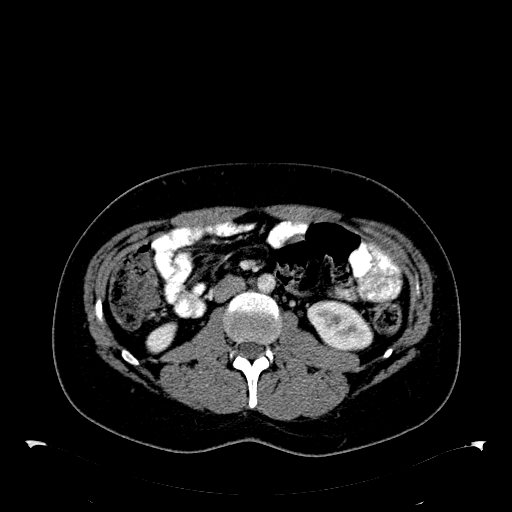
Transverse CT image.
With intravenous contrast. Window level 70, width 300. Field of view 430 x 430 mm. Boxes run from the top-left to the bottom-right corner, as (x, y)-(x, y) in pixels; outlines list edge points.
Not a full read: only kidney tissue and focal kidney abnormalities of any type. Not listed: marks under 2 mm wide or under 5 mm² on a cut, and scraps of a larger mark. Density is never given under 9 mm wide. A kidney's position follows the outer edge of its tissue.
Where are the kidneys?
The right renal parenchyma is at (144, 319)-(179, 356), at the level of its lower pole. Left kidney tissue: (305, 299)-(376, 353); the slice crosses its lower pole.
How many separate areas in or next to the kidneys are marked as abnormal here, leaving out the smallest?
None.
No lesion is recorded in either kidney on this cut.